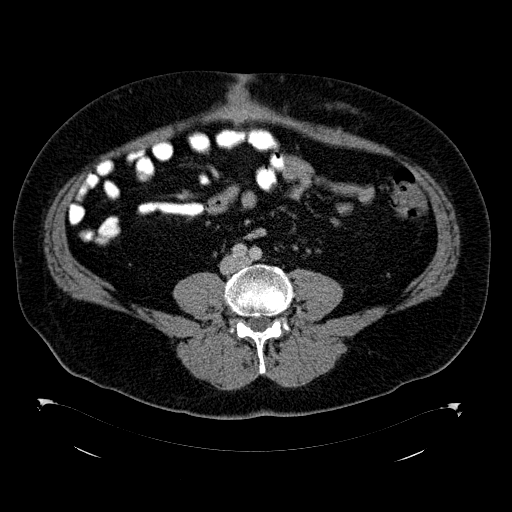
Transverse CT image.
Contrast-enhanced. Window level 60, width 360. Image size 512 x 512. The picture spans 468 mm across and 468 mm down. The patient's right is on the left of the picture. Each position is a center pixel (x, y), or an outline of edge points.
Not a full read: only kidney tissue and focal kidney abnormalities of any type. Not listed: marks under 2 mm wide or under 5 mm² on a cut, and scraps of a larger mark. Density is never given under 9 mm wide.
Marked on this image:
The slice lies below the level of the kidneys, by about 4 cm; no kidney tissue is cut.